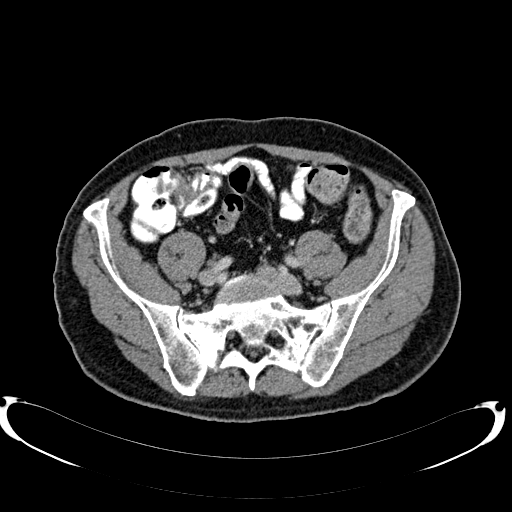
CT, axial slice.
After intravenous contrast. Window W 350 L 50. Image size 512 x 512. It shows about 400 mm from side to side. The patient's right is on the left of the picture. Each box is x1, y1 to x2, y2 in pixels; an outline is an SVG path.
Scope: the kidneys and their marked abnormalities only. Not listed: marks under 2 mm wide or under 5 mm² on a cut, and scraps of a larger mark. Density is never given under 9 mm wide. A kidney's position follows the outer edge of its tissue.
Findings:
No kidney is on this slice, which lies roughly 8 cm below the level of the kidneys.